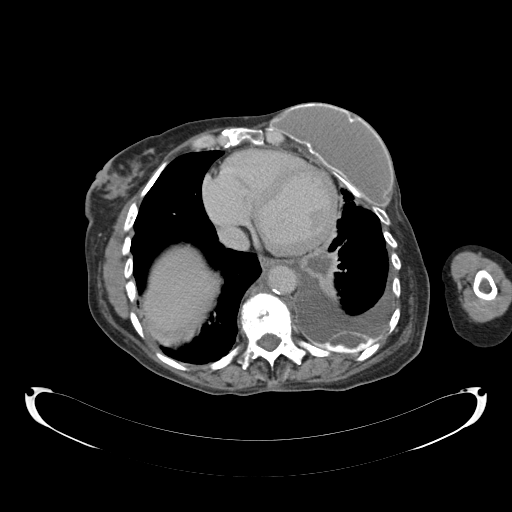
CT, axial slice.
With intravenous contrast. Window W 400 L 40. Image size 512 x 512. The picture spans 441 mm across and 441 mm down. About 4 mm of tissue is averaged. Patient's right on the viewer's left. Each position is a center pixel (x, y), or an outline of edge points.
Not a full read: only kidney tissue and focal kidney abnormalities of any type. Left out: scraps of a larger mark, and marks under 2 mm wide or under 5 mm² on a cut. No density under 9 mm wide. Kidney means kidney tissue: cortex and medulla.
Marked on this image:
The slice lies above the level of the kidneys, by about 4 cm; no kidney tissue is cut.